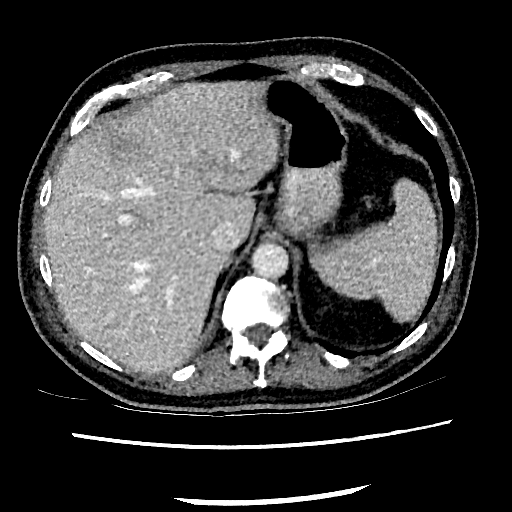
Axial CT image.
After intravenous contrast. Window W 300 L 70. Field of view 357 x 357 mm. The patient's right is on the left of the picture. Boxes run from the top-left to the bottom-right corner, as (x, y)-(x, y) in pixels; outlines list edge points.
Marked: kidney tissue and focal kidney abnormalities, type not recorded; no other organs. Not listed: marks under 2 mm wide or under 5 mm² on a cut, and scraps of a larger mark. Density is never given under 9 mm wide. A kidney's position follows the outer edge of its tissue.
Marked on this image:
No kidney is on this slice, which lies less than 3 cm above the level of the kidneys.